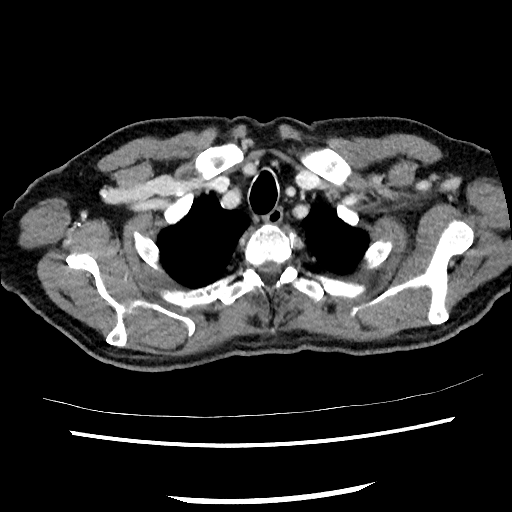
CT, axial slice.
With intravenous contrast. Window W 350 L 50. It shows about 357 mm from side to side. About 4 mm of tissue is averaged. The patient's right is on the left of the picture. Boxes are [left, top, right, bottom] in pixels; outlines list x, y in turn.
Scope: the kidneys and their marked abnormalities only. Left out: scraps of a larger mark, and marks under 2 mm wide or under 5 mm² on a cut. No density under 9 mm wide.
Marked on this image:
This slice is about 23 cm above the level of the kidneys and shows no kidney.